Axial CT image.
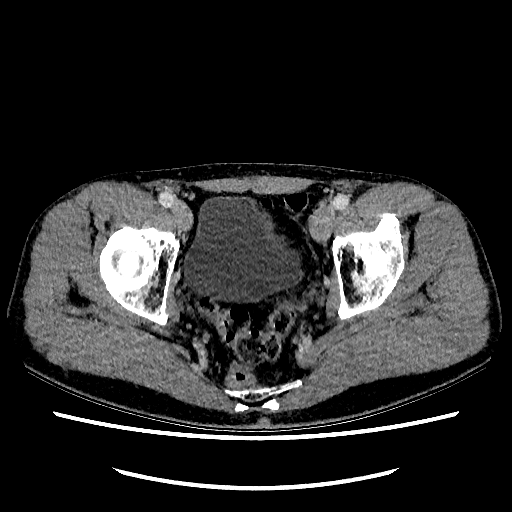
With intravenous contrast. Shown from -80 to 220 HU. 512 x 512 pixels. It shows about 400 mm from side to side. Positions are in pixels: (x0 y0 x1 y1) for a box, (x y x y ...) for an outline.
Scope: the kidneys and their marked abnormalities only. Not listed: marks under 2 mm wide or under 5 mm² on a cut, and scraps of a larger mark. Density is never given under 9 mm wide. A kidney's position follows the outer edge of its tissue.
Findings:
No kidney is on this slice, which lies about 17 cm below the level of the kidneys.